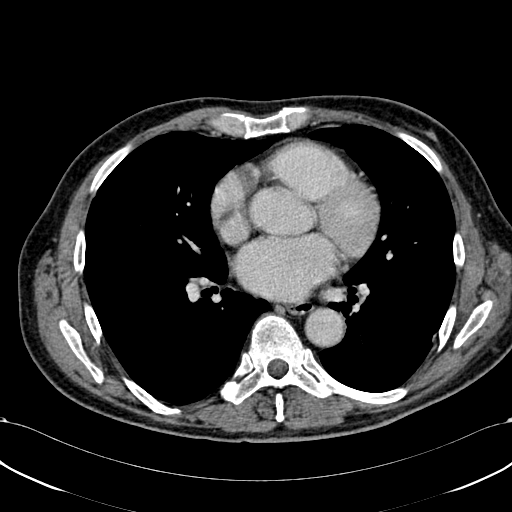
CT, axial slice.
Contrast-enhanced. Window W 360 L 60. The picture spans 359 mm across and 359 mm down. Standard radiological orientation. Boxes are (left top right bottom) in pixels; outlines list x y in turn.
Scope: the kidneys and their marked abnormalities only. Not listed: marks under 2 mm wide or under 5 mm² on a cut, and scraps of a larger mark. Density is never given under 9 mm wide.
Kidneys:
The slice lies above the level of the kidneys, by about 14 cm; no kidney tissue is cut.